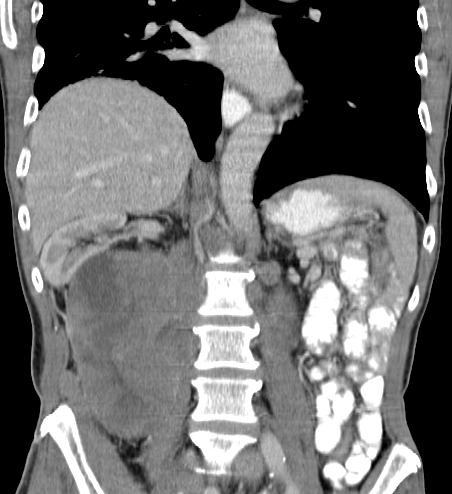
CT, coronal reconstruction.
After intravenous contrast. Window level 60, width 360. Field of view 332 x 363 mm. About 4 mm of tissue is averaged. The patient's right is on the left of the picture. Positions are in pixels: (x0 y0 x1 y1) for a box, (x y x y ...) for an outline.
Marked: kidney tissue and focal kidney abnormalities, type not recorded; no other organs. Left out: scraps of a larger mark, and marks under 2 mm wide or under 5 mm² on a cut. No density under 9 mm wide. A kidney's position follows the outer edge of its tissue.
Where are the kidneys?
Right kidney tissue: (38 207 128 289). No left kidney on this image.
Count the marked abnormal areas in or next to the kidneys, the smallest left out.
None.
No focal abnormality is marked in the right kidney on this image.